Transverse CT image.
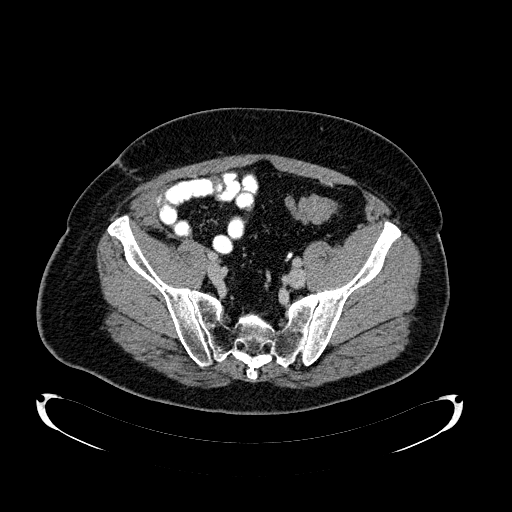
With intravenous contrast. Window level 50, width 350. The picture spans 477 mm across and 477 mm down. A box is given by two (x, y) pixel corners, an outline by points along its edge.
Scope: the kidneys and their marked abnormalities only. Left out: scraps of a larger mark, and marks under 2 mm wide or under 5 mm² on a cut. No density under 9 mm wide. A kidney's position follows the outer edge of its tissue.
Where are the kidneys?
This slice is about 12 cm below the level of the kidneys and shows no kidney.
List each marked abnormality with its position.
None.